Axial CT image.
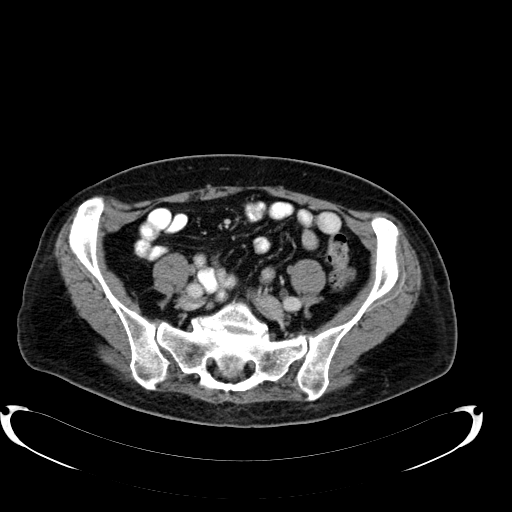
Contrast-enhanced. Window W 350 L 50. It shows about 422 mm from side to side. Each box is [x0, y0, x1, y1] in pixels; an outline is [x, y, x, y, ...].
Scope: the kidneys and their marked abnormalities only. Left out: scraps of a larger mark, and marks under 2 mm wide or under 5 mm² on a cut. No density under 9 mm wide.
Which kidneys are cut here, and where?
The slice lies below the level of the kidneys, by about 8 cm; no kidney tissue is cut.
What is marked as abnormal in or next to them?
None.